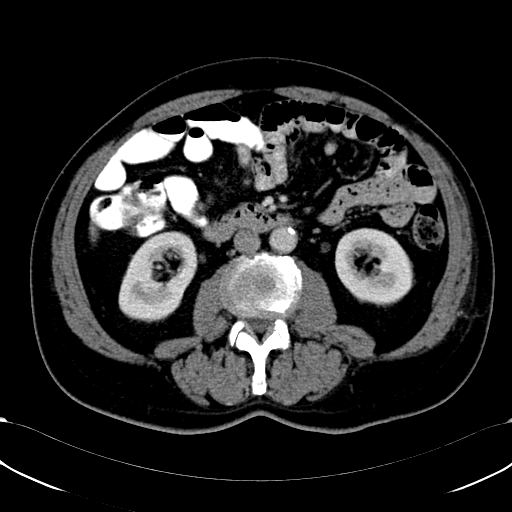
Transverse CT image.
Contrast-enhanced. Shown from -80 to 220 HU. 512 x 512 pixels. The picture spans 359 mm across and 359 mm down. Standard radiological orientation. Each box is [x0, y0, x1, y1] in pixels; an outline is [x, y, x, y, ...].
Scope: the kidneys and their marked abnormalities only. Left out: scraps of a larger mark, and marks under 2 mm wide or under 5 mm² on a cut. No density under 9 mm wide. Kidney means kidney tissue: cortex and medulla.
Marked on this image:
Right kidney [117, 230, 199, 323]. Left kidney [333, 226, 414, 307].
No focal abnormality is marked in either kidney on this image.